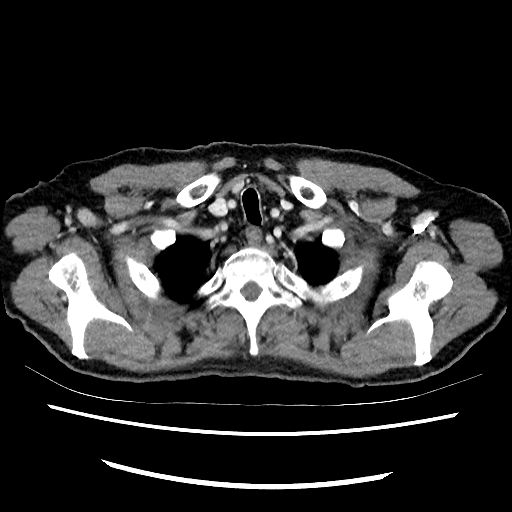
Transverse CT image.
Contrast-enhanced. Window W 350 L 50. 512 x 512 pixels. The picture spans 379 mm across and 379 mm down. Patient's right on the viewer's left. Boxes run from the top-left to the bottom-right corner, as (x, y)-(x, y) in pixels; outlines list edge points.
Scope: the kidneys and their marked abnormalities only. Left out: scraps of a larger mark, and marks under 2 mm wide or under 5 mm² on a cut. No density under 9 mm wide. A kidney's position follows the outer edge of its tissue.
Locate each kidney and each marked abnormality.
The slice lies above the level of the kidneys, by about 27 cm; no kidney tissue is cut.